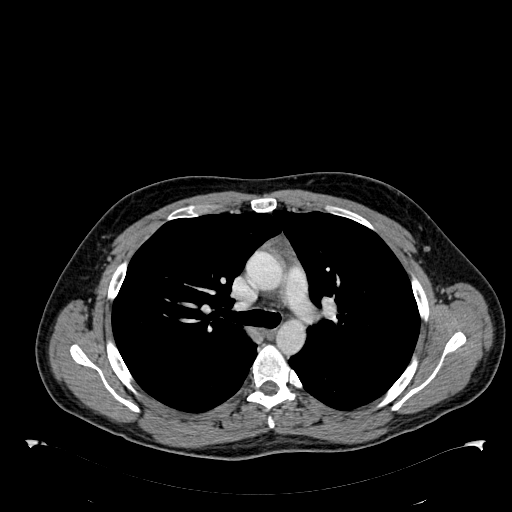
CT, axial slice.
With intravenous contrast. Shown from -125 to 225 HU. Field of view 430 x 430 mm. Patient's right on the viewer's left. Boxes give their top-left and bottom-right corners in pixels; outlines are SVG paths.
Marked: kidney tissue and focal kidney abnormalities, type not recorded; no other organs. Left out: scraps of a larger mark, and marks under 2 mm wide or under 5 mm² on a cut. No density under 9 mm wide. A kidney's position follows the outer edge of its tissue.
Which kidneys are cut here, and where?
This slice is about 18 cm above the level of the kidneys and shows no kidney.
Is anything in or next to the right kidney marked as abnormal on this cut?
No.
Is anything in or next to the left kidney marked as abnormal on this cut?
No.